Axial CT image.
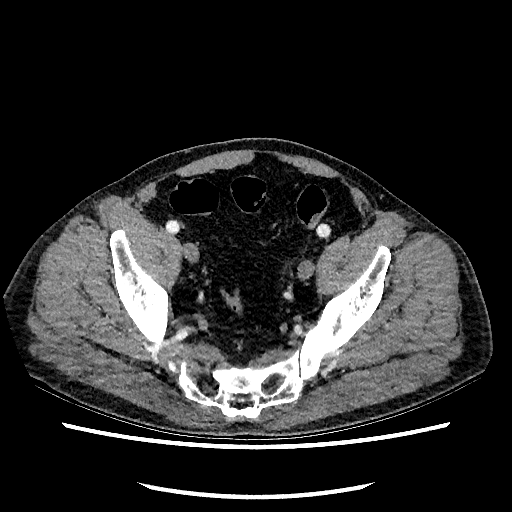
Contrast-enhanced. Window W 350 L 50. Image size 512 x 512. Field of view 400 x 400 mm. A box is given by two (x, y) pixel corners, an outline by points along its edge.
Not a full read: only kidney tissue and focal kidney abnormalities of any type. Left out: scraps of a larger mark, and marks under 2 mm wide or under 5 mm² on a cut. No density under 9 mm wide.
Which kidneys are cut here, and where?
No kidney is on this slice, which lies roughly 13 cm below the level of the kidneys.
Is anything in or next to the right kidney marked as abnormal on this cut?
No.
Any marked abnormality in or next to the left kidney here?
No.